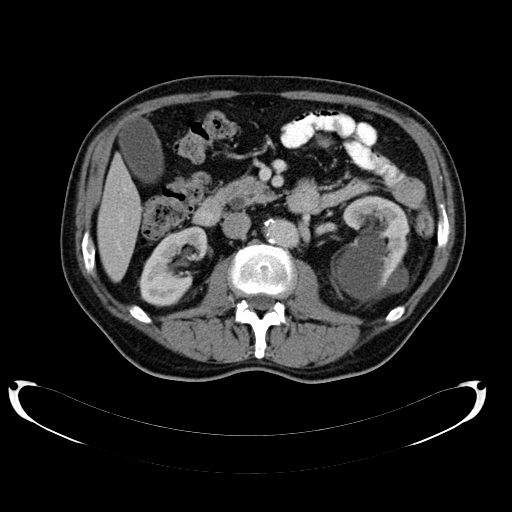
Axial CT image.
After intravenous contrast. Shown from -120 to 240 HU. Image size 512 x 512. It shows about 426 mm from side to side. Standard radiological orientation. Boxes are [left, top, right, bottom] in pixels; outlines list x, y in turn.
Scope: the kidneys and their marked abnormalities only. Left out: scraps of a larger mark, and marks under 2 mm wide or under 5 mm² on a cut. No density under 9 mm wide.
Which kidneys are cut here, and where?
The right renal parenchyma is at [139, 225, 209, 308]. Left kidney tissue: outline [365, 197, 382, 198, 397, 205, 402, 209, 409, 222, 409, 233, 402, 260, 397, 265, 397, 267, 391, 272, 385, 283, 386, 287, 380, 287, 380, 281, 382, 278, 381, 276, 383, 275, 382, 270, 384, 266, 382, 258, 384, 257, 383, 256, 385, 242, 382, 235, 389, 230, 389, 224, 387, 219, 379, 213, 374, 213, 366, 216, 360, 222, 358, 228, 353, 228, 346, 222, 344, 217, 345, 210, 349, 205].
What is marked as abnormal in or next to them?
Focal abnormality of the left kidney, 67 by 57 mm, outline [372, 233, 376, 233, 381, 238, 384, 238, 385, 241, 383, 255, 384, 258, 382, 259, 384, 262, 382, 271, 383, 276, 381, 277, 382, 278, 379, 286, 385, 287, 385, 282, 391, 271, 397, 266, 399, 266, 401, 263, 408, 271, 409, 282, 407, 288, 399, 294, 392, 294, 388, 296, 388, 295, 385, 299, 377, 302, 367, 302, 358, 300, 341, 289, 341, 286, 335, 279, 332, 272, 332, 259, 333, 255, 343, 248, 351, 247, 357, 244, 358, 240, 361, 237]; mean about 10 HU, near water density.
The right kidney shows no marked focal abnormality here.